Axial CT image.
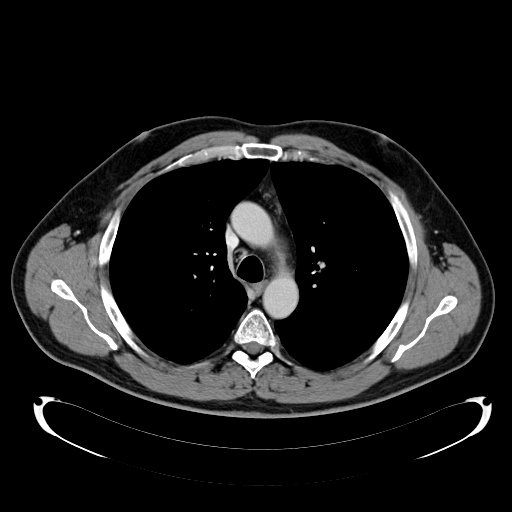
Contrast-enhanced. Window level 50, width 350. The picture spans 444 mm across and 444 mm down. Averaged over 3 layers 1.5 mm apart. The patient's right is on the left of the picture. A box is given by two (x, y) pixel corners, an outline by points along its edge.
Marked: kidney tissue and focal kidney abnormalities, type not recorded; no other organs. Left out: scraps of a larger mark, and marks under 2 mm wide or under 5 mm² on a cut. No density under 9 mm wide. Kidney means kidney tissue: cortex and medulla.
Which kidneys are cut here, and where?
The slice lies above the level of the kidneys, by roughly 20 cm; no kidney tissue is cut.
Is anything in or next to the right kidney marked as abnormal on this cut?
No.
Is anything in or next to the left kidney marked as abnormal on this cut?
No.